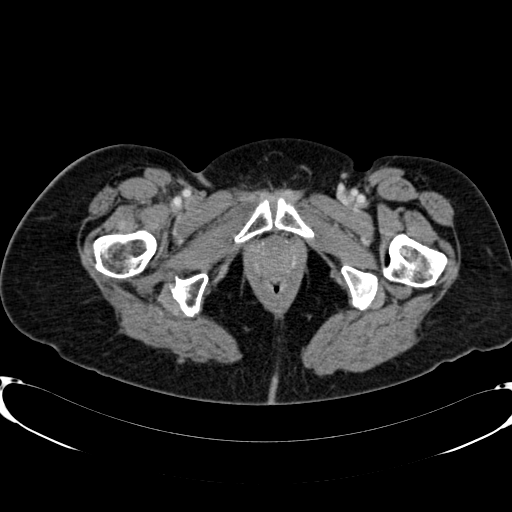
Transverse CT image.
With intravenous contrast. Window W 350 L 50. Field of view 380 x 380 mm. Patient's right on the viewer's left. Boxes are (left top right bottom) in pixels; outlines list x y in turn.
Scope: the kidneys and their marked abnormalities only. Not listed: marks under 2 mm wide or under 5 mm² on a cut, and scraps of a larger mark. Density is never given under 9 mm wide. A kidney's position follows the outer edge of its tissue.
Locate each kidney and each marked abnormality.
This slice is about 19 cm below the level of the kidneys and shows no kidney.